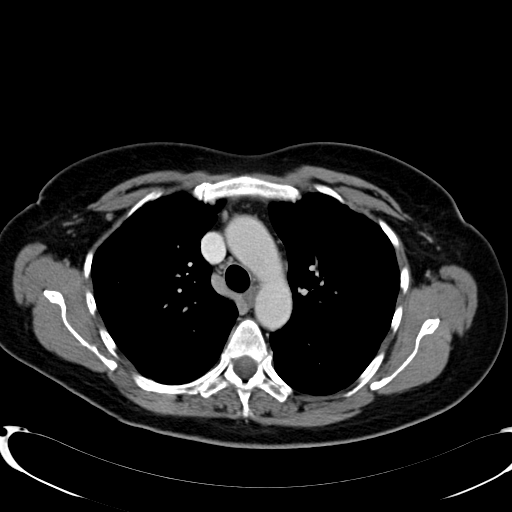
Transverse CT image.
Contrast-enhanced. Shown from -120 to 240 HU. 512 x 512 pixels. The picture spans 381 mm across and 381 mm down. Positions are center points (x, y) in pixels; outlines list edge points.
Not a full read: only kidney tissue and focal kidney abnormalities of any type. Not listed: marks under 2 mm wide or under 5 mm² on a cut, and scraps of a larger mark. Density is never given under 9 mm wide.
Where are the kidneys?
The slice lies above the level of the kidneys, by about 18 cm; no kidney tissue is cut.
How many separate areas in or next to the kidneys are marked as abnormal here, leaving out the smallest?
None.